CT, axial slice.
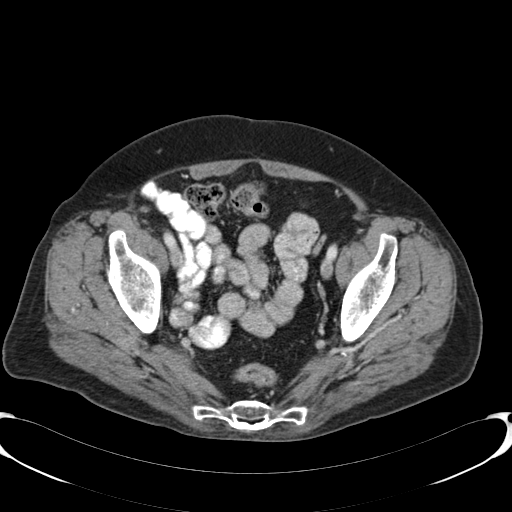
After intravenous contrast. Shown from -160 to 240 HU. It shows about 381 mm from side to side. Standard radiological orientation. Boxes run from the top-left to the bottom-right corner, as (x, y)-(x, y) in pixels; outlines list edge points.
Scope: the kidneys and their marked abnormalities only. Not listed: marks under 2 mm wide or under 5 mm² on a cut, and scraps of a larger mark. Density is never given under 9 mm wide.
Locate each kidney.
This slice is about 9 cm below the level of the kidney and shows no kidney.
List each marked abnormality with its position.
None.